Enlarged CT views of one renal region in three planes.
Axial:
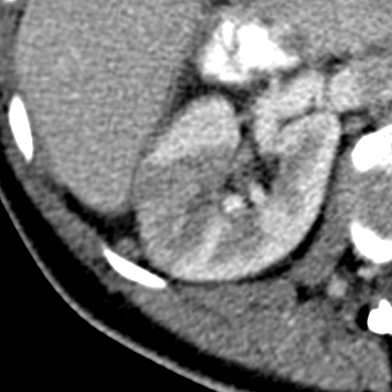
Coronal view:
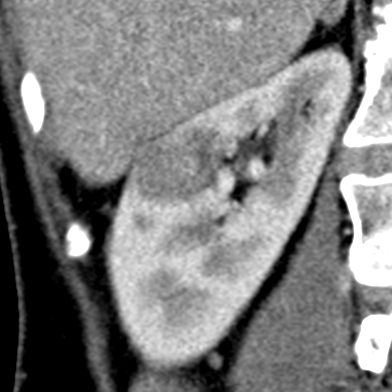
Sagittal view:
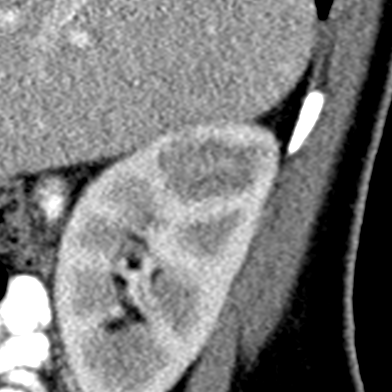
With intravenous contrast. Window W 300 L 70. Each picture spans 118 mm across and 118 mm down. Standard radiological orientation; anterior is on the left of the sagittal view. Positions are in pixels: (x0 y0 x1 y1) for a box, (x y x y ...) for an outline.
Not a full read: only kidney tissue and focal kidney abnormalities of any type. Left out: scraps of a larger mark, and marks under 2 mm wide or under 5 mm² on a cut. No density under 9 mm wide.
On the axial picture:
Right kidney tissue: outline (207 95 218 95 228 102 231 105 233 117 238 123 239 152 233 158 238 163 227 179 225 187 233 192 235 196 239 195 244 199 248 199 253 204 254 202 255 187 261 186 267 189 271 184 272 178 276 177 277 133 281 125 297 122 302 117 312 117 321 112 332 113 333 117 338 120 339 134 334 165 325 181 324 195 316 216 312 219 305 235 298 240 297 245 292 248 290 253 282 257 275 265 259 273 239 278 206 280 176 278 171 273 166 273 163 268 155 265 153 260 141 251 143 243 138 235 139 202 152 208 181 209 203 209 208 206 221 204 218 201 211 201 209 195 215 188 214 183 210 178 211 172 156 167 145 169 143 170 146 172 146 176 137 176 137 170 141 167 142 160 145 158 148 150 152 148 153 143 165 130 166 125 186 105 203 99).
The right kidney has a focal abnormality of 27 by 16 mm, lateral part, outline (155 167 212 172 210 177 214 182 215 189 208 196 212 201 219 201 221 205 209 206 204 209 149 207 144 203 147 200 143 197 141 188 137 185 139 181 147 180 135 177 145 176 150 173 145 169); average density 80 HU, close to the kidney tissue beside it (about 95 HU).
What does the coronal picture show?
Right kidney tissue: outline (325 49 335 51 346 61 350 73 350 87 337 121 334 138 328 148 323 168 311 191 306 208 301 213 295 227 289 234 267 277 261 283 257 292 212 349 187 362 153 361 131 341 120 312 113 282 111 235 116 207 123 197 129 179 136 178 140 195 146 199 173 199 194 193 208 181 213 170 212 162 216 151 213 134 208 129 195 128 183 133 174 141 160 148 155 149 153 144 184 119 200 113 206 108 259 83 310 53).
29 by 19 mm focal abnormality of the right kidney, lateral interpolar region, outline (193 128 209 129 215 137 217 150 212 164 213 172 209 181 200 190 186 197 175 199 142 198 137 186 135 171 146 153 171 142 180 134).
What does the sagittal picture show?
Right kidney tissue: outline (200 121 253 123 272 134 278 144 278 164 268 187 253 238 238 269 238 274 231 282 226 307 220 314 207 343 168 391 82 391 76 383 72 365 66 358 58 323 56 301 57 266 66 224 86 188 108 166 134 152 153 138).
Focal abnormality of the right kidney, 19 by 13 mm, outline (186 134 191 134 196 140 208 145 209 149 206 187 201 197 187 198 182 196 177 186 172 181 168 147 173 140).
Axial (133 165 223 211), coronal (133 126 219 201) and sagittal (166 132 211 200) show the same focal abnormality: right kidney, lateral interpolar region, 26 x 13 x 21 mm (transverse x AP x craniocaudal).